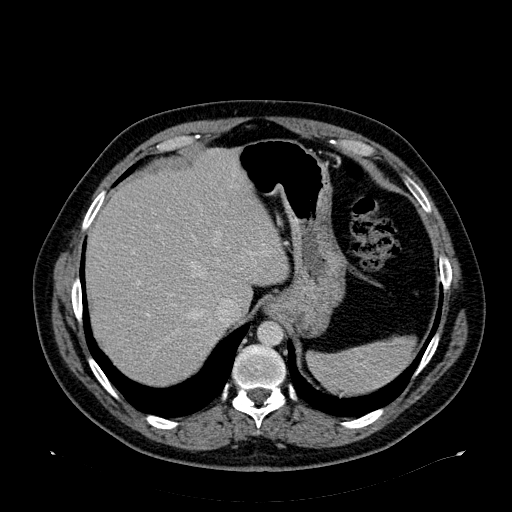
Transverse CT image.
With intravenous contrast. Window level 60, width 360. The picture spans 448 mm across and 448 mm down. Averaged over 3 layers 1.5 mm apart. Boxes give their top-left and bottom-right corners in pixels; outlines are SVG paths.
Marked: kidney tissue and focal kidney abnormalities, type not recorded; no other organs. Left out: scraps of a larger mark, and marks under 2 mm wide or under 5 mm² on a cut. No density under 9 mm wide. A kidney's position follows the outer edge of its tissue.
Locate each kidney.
This slice is about 4 cm above the level of the kidneys and shows no kidney.
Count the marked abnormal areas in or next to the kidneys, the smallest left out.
None.